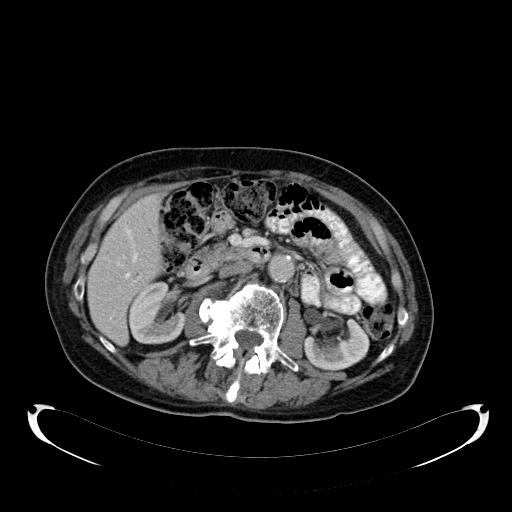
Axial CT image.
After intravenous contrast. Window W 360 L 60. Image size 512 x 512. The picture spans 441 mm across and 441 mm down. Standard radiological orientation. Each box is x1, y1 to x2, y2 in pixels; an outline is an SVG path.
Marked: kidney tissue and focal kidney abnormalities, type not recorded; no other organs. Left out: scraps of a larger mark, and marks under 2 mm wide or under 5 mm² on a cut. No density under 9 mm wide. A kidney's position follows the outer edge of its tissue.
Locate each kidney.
Right kidney tissue: x1=128 y1=280 x2=187 y2=347, cut through its middle third. Left kidney x1=302 y1=317 x2=371 y2=372, at the level of its middle third.
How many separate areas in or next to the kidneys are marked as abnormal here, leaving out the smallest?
None.
No focal abnormality is marked in either kidney on this image.